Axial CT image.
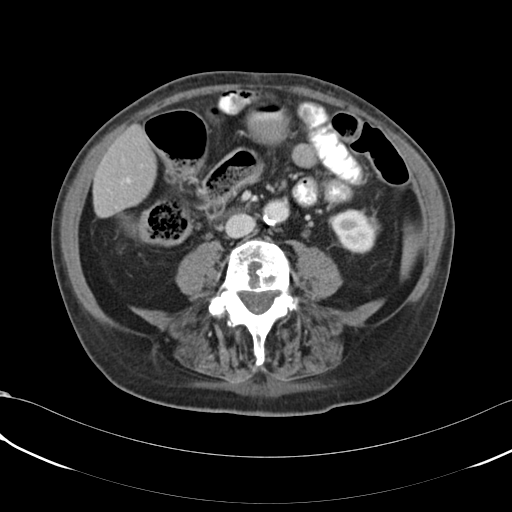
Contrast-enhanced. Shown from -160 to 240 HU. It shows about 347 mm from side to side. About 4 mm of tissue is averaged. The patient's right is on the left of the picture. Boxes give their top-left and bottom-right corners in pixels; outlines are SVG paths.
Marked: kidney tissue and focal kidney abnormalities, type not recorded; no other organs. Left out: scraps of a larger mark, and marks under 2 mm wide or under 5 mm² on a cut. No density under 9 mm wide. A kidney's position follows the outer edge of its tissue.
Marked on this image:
No right kidney on this image. Left kidney tissue: outline M350 210L363 212L370 220H372L375 218L376 223L378 224L375 242L373 243L372 248L369 251L354 252L350 249L345 248L339 242L338 236L333 230L331 223L332 218L335 215Z.
No focal abnormality is marked in the left kidney on this image.